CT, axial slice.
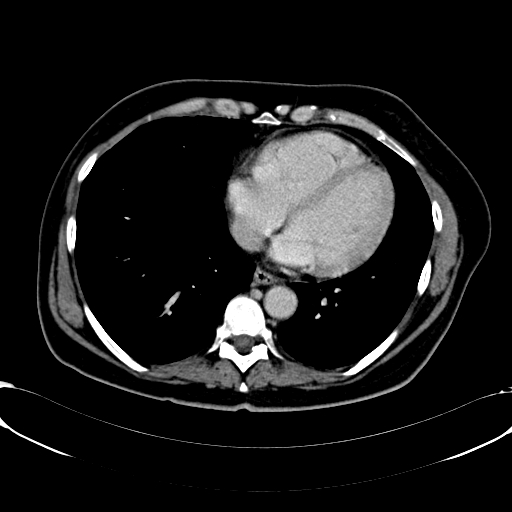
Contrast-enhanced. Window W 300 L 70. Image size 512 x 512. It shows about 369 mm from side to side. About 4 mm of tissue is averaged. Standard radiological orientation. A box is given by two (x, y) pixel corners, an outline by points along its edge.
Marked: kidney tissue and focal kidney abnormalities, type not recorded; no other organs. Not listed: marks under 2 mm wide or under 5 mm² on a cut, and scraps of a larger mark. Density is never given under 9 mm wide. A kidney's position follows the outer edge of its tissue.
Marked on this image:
This slice is roughly 8 cm above the level of the kidneys and shows no kidney.